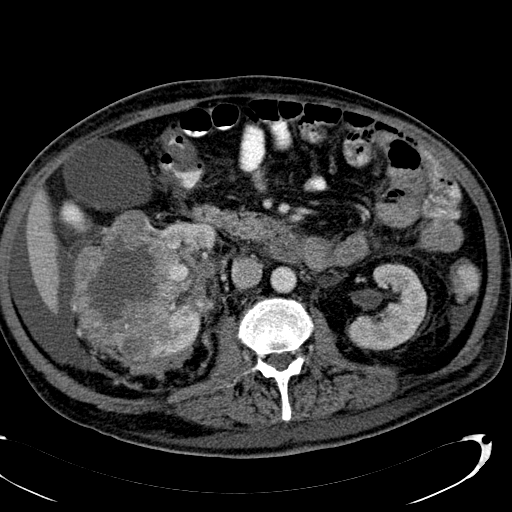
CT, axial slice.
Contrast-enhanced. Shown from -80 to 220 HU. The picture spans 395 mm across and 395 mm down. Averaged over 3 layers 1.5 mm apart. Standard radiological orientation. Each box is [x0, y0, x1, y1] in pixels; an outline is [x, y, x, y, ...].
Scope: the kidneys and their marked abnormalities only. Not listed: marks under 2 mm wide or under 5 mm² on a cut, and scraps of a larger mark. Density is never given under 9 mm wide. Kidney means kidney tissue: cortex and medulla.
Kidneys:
Right kidney tissue: in two parts, outline [199, 263, 201, 267, 196, 273, 196, 279, 198, 281, 197, 284, 203, 287, 207, 285, 208, 305, 200, 323, 200, 329, 198, 330, 197, 337, 194, 339, 192, 346, 175, 351, 161, 352, 160, 350, 162, 343, 171, 341, 177, 332, 177, 331, 172, 327, 172, 320, 176, 313, 180, 296, 188, 283, 189, 277, 187, 265, 196, 265] and outline [178, 222, 198, 222, 211, 227, 216, 234, 215, 246, 195, 249, 187, 245, 185, 245, 177, 253, 176, 241, 174, 237, 168, 231, 164, 230, 164, 227]. Left kidney [347, 262, 429, 352].
13.1 x 9.4 cm abnormality of the right kidney, outline [130, 211, 144, 211, 149, 216, 152, 224, 156, 228, 169, 231, 176, 240, 177, 255, 179, 259, 186, 264, 188, 268, 188, 284, 180, 297, 178, 308, 172, 321, 172, 326, 177, 330, 177, 333, 172, 341, 164, 342, 162, 344, 160, 350, 162, 352, 169, 352, 192, 346, 194, 353, 193, 356, 181, 367, 166, 372, 162, 376, 162, 378, 155, 378, 148, 374, 134, 377, 131, 375, 127, 368, 122, 366, 115, 359, 107, 355, 99, 354, 83, 338, 79, 328, 77, 314, 71, 305, 73, 292, 73, 269, 78, 253, 81, 249, 85, 247, 100, 243, 102, 241, 105, 231, 110, 228, 115, 217]; attenuation near 50 HU, darker than the nearby kidney tissue (about 90 HU). The right kidney has an abnormality of 1.9 x 1.1 cm, at [195, 260, 215, 284]; mean about 45 HU, close to the kidney tissue beside it (about 40 HU).